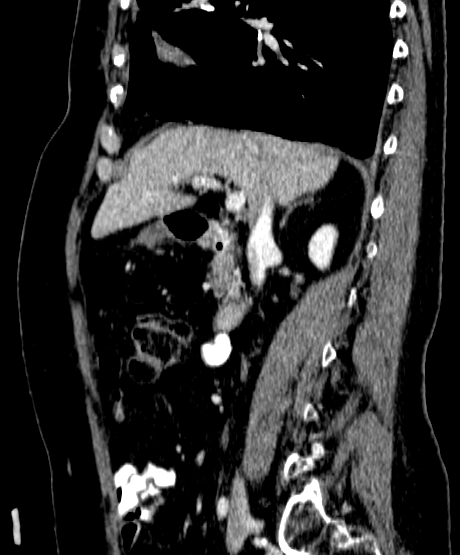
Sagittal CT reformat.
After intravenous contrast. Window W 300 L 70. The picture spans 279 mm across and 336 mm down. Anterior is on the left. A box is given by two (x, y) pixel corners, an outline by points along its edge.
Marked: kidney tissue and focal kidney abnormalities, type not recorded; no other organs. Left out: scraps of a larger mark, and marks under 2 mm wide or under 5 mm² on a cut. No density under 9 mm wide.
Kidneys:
The right renal parenchyma is at (308, 221)-(340, 270).
The right kidney shows no marked abnormality here.